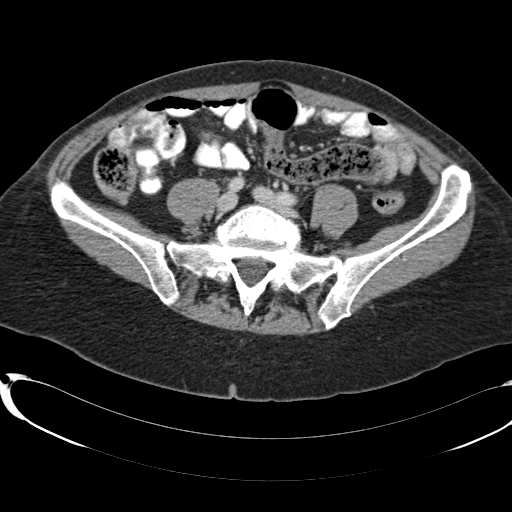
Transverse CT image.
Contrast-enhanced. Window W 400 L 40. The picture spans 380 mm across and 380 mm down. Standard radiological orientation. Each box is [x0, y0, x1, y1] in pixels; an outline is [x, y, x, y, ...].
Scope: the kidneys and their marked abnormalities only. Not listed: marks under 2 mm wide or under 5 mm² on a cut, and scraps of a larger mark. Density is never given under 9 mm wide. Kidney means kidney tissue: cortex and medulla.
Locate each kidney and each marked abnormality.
This slice is less than 3 cm below the level of the kidneys and shows no kidney.